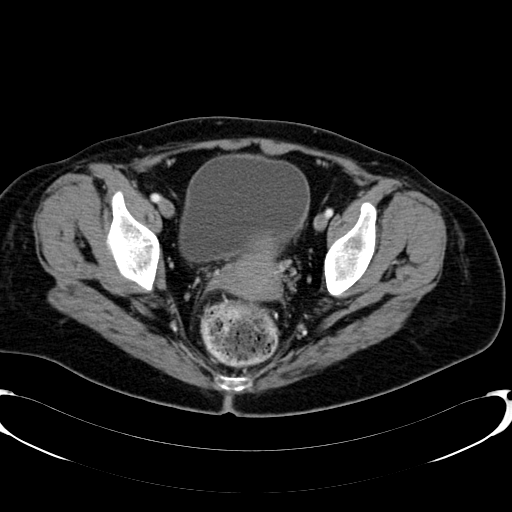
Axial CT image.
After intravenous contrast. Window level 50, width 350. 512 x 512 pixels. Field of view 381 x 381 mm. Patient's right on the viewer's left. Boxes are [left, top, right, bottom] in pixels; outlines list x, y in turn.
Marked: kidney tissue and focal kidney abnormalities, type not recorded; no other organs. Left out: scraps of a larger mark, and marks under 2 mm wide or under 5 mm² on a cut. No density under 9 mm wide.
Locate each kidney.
The slice lies below the level of the kidneys, by about 13 cm; no kidney tissue is cut.
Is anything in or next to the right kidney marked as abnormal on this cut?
No.
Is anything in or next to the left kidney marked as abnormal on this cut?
No.